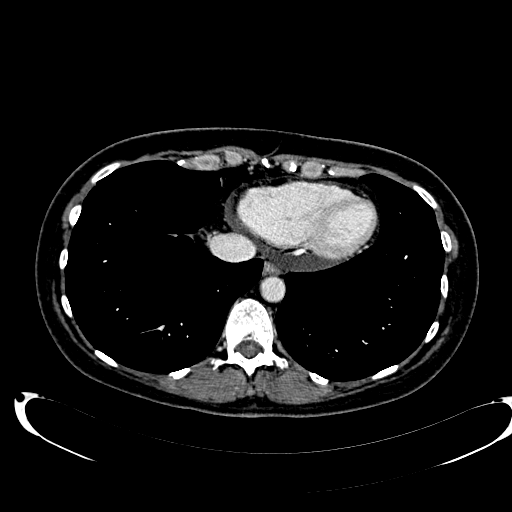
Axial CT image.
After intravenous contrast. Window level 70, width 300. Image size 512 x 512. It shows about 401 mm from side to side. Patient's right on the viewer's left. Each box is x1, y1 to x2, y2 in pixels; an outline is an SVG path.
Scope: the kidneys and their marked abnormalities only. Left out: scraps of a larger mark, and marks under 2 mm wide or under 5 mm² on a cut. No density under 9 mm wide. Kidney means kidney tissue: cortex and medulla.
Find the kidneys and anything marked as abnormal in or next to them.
No kidney is on this slice, which lies roughly 6 cm above the level of the kidneys.